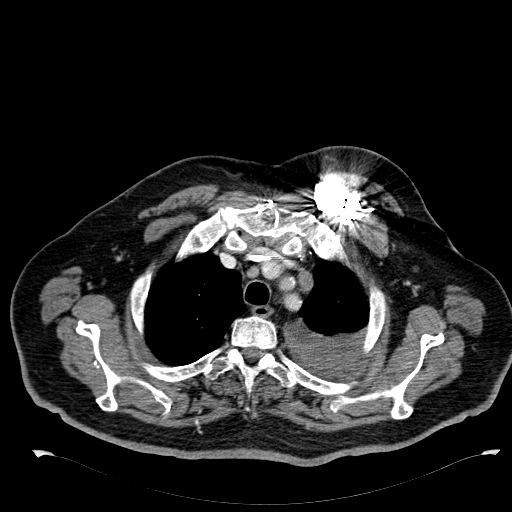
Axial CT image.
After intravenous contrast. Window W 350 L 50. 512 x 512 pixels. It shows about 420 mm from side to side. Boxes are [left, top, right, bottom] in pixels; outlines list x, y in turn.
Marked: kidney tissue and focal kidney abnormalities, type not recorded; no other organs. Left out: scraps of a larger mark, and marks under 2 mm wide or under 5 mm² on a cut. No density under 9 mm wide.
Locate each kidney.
This slice is about 23 cm above the level of the kidneys and shows no kidney.
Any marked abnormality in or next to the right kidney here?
No.
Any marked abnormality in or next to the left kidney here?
No.